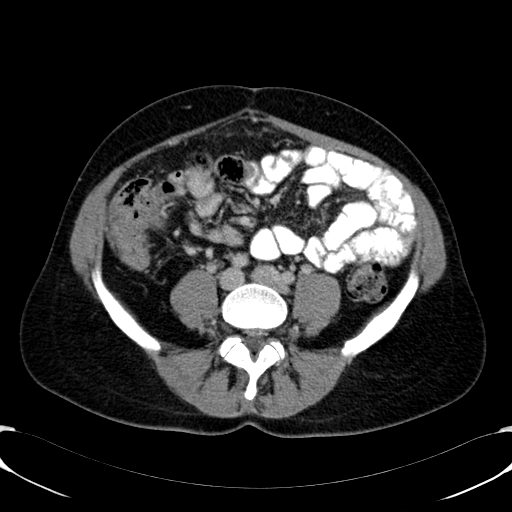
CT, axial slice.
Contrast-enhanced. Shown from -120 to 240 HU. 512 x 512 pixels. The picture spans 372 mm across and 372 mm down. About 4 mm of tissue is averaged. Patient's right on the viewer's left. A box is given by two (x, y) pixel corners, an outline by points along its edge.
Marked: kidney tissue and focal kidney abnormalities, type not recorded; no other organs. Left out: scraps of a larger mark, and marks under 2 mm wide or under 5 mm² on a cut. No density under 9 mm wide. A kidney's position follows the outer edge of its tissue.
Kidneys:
The slice lies below the level of the kidneys, by less than 3 cm; no kidney tissue is cut.